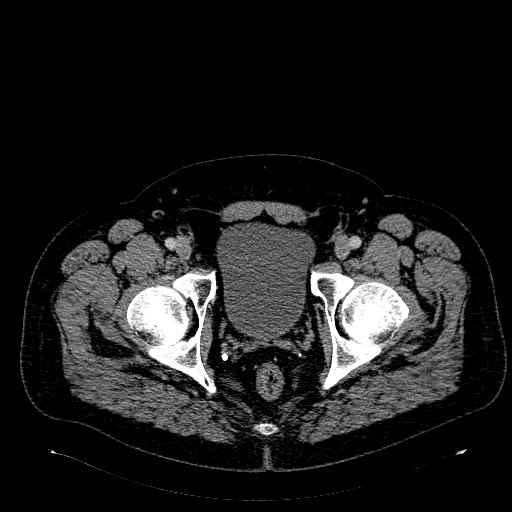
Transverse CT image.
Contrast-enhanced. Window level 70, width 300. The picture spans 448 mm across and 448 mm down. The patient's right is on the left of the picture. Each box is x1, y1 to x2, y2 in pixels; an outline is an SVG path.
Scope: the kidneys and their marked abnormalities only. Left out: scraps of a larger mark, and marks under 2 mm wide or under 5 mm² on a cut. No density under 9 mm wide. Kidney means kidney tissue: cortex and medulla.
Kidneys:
No kidney is on this slice, which lies about 21 cm below the level of the kidneys.